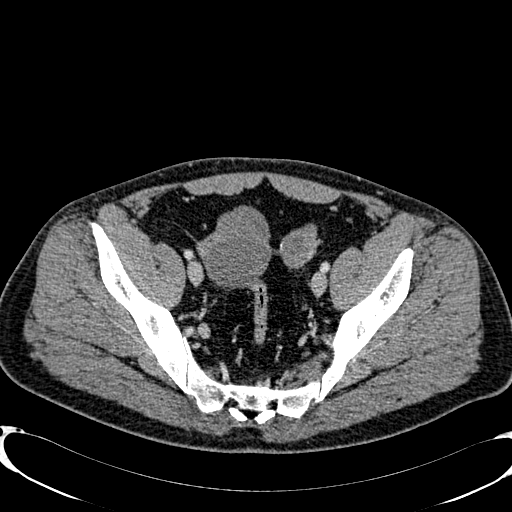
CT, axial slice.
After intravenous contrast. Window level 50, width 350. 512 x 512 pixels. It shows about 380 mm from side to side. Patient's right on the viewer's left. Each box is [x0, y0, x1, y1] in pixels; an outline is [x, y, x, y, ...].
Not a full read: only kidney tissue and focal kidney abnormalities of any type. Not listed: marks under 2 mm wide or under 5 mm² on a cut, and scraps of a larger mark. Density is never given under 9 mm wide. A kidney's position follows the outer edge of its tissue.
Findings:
The slice lies below the level of the kidneys, by about 16 cm; no kidney tissue is cut.